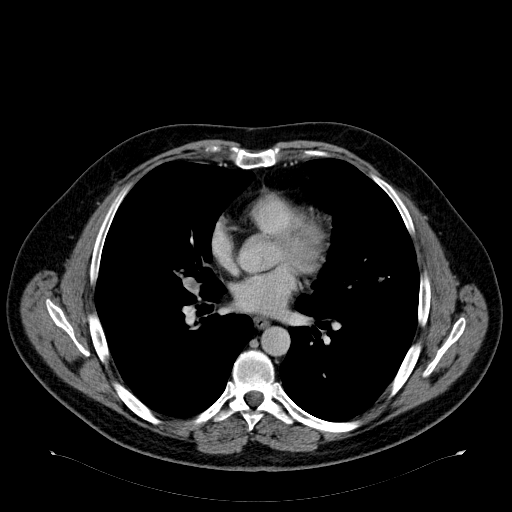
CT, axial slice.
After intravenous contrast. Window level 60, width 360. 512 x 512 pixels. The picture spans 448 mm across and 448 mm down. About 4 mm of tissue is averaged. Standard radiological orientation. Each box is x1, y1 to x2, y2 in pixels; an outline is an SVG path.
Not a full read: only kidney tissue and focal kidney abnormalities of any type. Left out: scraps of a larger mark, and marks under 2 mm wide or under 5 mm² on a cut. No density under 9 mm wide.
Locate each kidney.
The slice lies above the level of the kidneys, by roughly 13 cm; no kidney tissue is cut.
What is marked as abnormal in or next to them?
None.